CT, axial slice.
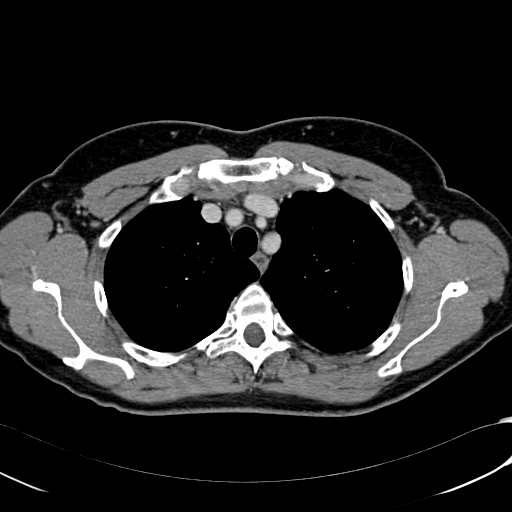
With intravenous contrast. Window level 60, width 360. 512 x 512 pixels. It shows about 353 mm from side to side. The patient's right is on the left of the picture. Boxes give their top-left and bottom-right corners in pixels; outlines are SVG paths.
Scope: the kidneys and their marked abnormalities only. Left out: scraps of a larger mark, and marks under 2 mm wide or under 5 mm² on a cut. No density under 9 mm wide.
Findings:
No kidney is on this slice, which lies about 21 cm above the level of the kidneys.